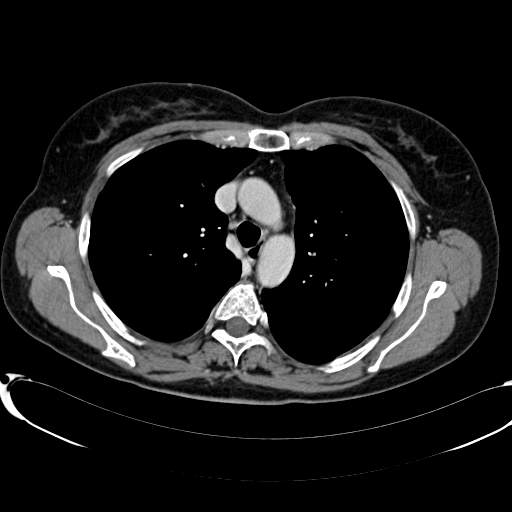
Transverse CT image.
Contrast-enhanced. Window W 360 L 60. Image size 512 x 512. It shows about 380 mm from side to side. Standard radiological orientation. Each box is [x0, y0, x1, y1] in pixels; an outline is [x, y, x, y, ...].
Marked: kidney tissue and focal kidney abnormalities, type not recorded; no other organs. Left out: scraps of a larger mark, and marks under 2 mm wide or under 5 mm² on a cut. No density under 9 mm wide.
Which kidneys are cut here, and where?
No kidney is on this slice, which lies roughly 21 cm above the level of the kidneys.
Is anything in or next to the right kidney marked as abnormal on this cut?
No.
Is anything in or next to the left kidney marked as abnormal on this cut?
No.